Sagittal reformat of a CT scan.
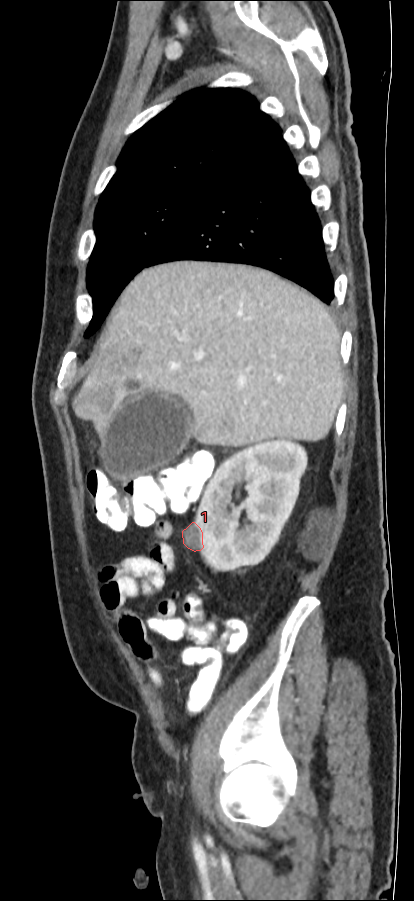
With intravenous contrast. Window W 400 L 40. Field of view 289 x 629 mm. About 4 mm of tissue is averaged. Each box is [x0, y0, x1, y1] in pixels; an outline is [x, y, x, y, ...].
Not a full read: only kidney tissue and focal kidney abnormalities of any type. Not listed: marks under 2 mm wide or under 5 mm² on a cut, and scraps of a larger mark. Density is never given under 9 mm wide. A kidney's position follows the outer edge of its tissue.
Right kidney tissue: outline [275, 440, 285, 440, 298, 444, 304, 448, 306, 452, 306, 470, 301, 478, 301, 489, 295, 502, 295, 507, 289, 519, 285, 523, 279, 539, 269, 551, 268, 556, 262, 562, 255, 566, 243, 567, 232, 571, 217, 570, 207, 562, 203, 553, 200, 550, 202, 547, 200, 540, 201, 535, 199, 529, 194, 524, 196, 521, 199, 507, 204, 497, 206, 488, 220, 465, 232, 455, 243, 449, 254, 446, 259, 443].
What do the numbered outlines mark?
1. 18 x 13 mm abnormality of the right kidney, anterior lower pole, mean about 50 HU, lower than the kidney tissue beside it (about 155 HU).